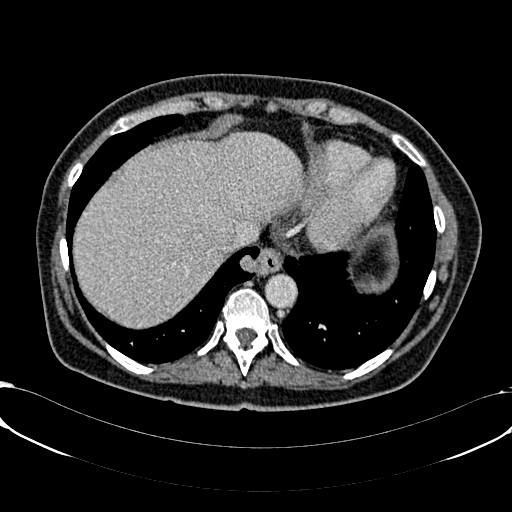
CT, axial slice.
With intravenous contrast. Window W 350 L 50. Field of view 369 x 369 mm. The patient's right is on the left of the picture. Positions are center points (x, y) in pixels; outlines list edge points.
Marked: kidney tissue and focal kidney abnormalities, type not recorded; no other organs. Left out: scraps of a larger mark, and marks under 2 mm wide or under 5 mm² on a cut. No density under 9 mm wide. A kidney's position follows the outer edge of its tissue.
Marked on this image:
The slice lies above the level of the kidneys, by roughly 5 cm; no kidney tissue is cut.